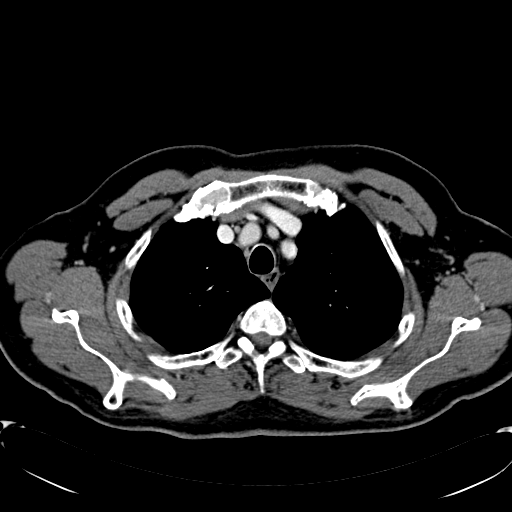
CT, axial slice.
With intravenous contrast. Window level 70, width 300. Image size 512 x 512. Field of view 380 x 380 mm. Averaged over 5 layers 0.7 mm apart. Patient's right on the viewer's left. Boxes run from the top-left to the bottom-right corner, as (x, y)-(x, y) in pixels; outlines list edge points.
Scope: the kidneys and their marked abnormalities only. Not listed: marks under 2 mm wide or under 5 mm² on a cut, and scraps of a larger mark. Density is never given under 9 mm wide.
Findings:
This slice is about 22 cm above the level of the kidney and shows no kidney.